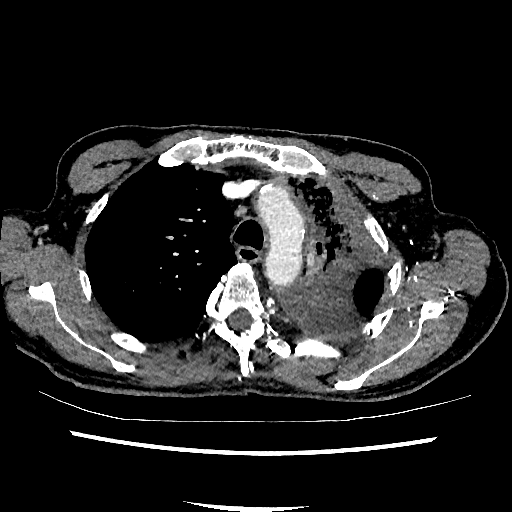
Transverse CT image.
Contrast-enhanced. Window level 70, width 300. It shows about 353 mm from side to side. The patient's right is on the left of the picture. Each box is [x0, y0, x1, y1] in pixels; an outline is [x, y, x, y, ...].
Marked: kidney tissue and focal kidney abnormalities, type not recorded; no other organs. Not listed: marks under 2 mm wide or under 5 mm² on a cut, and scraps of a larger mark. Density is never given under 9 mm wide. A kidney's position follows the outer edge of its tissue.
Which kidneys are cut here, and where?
No kidney is on this slice, which lies roughly 18 cm above the level of the kidneys.
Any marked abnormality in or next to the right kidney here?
No.
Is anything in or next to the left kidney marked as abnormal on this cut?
No.